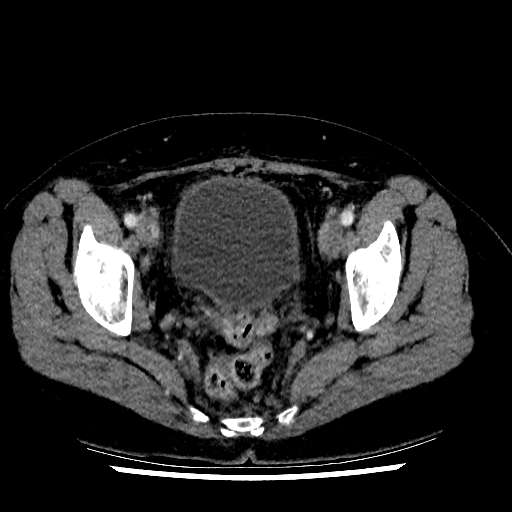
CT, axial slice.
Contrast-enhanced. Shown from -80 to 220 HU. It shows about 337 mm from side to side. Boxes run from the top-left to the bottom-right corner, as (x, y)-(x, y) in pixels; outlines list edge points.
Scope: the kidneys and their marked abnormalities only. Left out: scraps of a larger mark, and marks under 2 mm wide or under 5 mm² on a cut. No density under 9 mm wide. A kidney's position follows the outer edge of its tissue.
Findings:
This slice is roughly 14 cm below the level of the kidneys and shows no kidney.